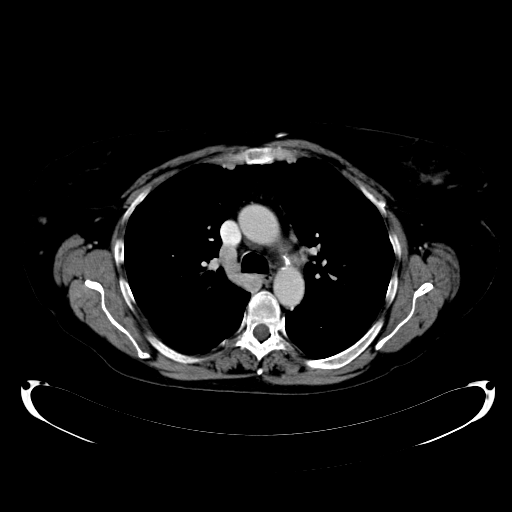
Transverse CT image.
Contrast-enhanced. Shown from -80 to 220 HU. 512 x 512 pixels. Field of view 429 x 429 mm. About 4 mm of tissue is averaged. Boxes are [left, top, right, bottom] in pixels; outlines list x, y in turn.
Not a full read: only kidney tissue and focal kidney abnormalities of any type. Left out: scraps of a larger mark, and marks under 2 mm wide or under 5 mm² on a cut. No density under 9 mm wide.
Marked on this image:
This slice is about 16 cm above the level of the kidney and shows no kidney.